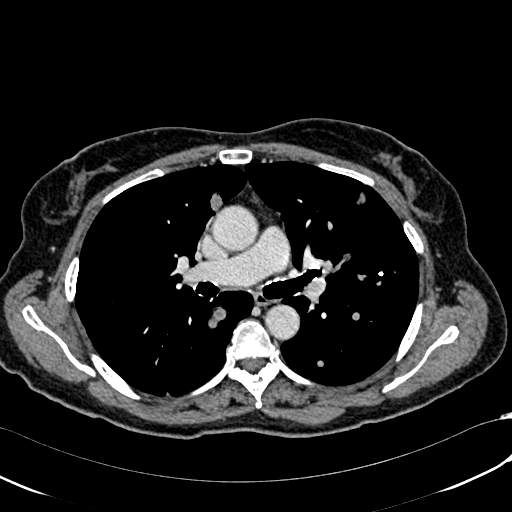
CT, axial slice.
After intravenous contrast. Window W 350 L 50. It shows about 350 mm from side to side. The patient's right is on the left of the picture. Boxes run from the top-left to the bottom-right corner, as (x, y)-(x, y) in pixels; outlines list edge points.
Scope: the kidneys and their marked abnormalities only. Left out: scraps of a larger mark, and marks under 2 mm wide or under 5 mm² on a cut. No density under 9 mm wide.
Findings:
No kidney is on this slice, which lies about 16 cm above the level of the kidneys.